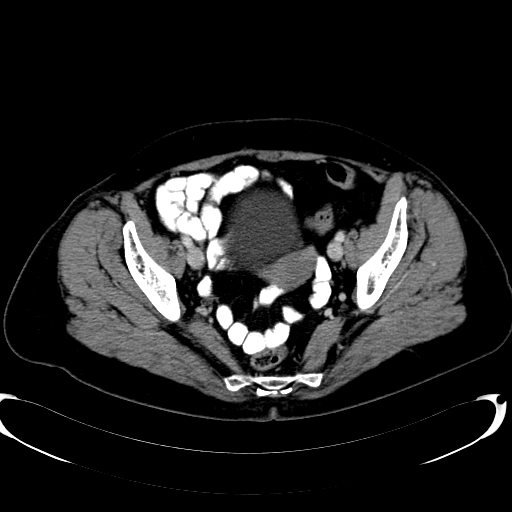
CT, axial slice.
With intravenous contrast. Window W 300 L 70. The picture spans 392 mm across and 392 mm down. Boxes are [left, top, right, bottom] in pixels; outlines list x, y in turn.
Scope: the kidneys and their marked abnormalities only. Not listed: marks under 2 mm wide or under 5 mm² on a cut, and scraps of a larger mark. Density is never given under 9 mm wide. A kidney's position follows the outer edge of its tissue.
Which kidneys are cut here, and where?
This slice is roughly 11 cm below the level of the kidneys and shows no kidney.
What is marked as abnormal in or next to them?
None.